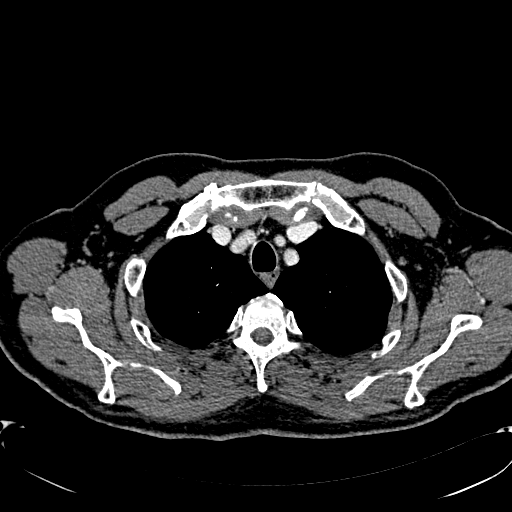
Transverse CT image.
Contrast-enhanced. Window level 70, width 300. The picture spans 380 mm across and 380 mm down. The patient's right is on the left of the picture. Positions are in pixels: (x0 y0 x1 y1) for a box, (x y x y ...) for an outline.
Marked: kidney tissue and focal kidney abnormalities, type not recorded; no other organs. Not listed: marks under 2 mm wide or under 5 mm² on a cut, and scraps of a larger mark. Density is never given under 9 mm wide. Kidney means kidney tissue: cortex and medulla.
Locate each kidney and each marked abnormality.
No kidney is on this slice, which lies about 23 cm above the level of the kidney.